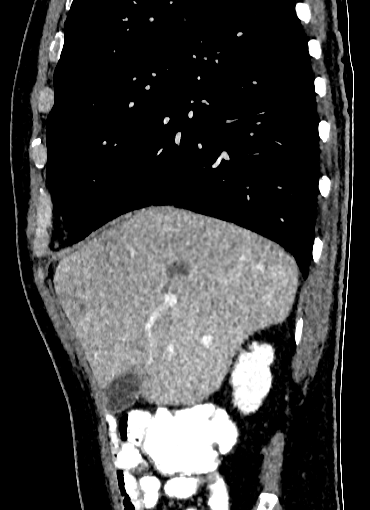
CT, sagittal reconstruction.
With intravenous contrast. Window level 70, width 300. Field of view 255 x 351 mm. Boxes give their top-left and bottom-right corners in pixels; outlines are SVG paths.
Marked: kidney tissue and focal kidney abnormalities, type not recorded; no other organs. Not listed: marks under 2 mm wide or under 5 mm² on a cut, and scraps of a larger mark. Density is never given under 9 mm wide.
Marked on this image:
Right kidney tissue: x1=231 y1=339 x2=275 y2=414.
The right kidney shows no marked lesion here.